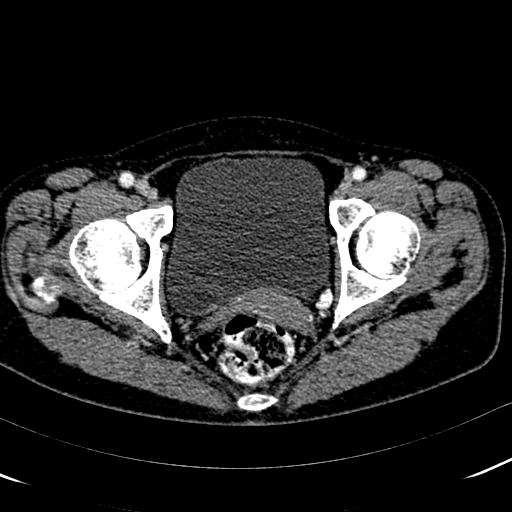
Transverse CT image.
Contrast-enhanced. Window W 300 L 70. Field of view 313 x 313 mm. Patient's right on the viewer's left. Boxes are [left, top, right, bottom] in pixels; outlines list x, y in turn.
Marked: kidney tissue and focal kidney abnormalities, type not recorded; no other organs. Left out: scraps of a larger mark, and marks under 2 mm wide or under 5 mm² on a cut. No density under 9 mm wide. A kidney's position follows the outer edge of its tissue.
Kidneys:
No kidney is on this slice, which lies about 17 cm below the level of the kidneys.